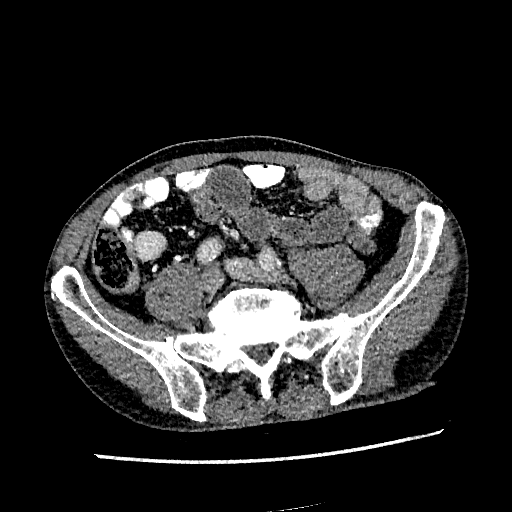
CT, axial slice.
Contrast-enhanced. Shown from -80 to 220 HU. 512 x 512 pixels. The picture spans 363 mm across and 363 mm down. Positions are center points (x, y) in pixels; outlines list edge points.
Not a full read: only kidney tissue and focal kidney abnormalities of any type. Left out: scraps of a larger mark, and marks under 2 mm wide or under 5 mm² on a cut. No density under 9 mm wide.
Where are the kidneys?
The slice lies below the level of the kidneys, by roughly 4 cm; no kidney tissue is cut.
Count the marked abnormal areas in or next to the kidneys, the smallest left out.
None.